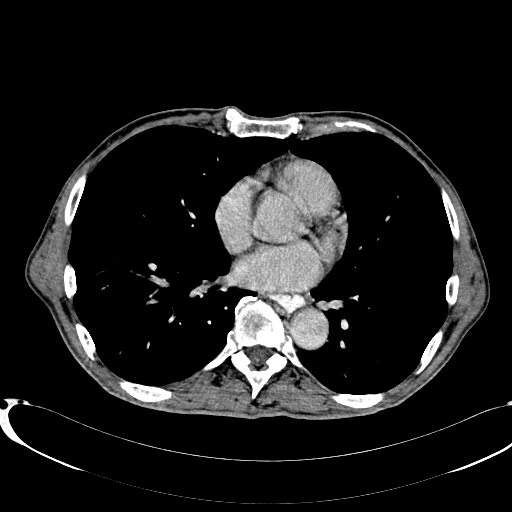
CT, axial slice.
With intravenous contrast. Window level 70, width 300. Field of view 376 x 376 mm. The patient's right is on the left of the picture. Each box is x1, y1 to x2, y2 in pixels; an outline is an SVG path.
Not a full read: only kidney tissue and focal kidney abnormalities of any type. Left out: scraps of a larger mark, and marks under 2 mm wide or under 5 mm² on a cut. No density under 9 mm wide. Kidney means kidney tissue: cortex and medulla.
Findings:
The slice lies above the level of the kidneys, by about 9 cm; no kidney tissue is cut.